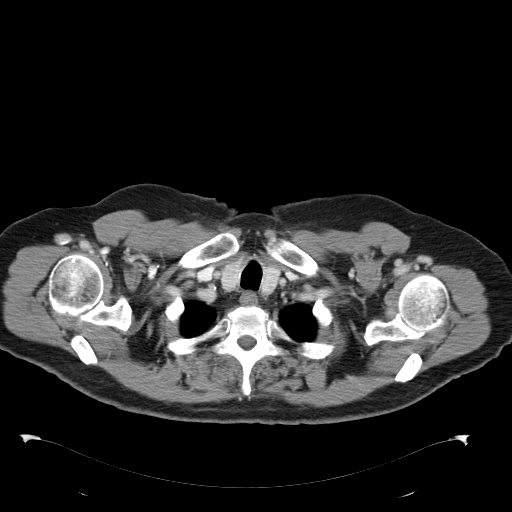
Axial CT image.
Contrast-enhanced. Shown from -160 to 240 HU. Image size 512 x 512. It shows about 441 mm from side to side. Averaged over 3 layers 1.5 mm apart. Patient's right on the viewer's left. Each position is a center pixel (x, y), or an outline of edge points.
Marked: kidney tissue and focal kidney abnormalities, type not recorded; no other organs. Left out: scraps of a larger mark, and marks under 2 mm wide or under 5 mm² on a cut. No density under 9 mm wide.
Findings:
The slice lies above the level of the kidneys, by roughly 23 cm; no kidney tissue is cut.